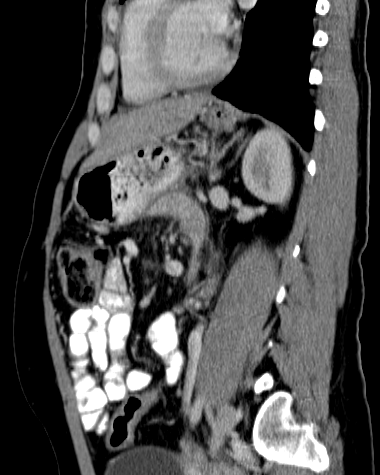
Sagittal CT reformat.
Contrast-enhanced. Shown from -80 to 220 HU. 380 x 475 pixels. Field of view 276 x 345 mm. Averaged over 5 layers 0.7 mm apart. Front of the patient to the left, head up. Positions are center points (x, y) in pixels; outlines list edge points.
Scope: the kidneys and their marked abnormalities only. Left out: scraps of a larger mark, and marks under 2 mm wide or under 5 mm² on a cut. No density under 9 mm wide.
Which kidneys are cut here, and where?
Left kidney tissue: outline (269, 127) (279, 128) (283, 132) (290, 145) (290, 156) (292, 161) (292, 183) (290, 185) (289, 198) (287, 202) (281, 207) (266, 203) (263, 200) (259, 200) (251, 194) (246, 187) (246, 184) (242, 176) (242, 165) (245, 158) (248, 143) (256, 132).
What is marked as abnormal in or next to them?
The left kidney shows no marked focal lesion here.